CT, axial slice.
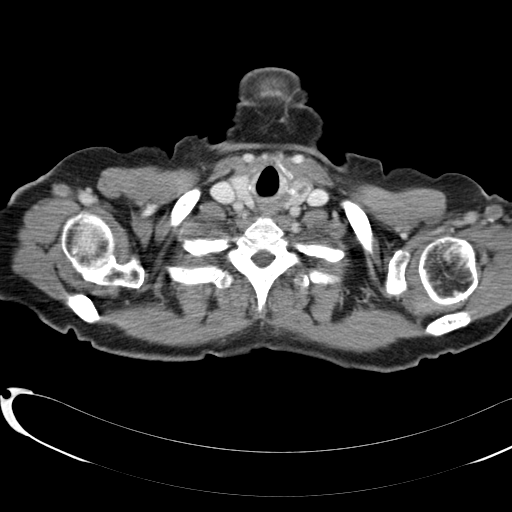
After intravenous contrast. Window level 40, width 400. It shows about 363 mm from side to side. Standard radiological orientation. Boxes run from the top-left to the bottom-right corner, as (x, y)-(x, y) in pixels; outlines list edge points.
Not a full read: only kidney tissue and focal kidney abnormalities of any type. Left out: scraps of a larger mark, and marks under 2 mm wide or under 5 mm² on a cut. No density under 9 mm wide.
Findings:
The slice lies above the level of the kidneys, by roughly 26 cm; no kidney tissue is cut.